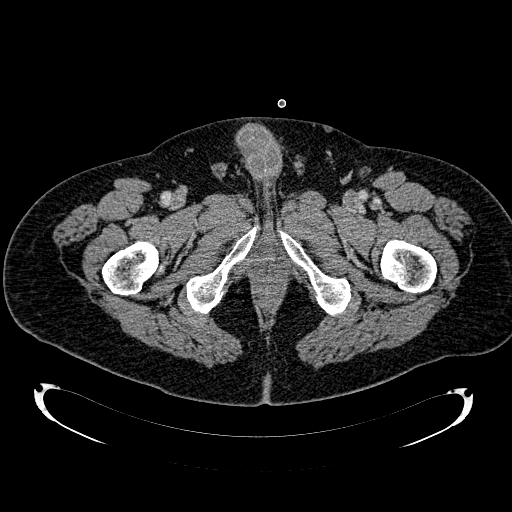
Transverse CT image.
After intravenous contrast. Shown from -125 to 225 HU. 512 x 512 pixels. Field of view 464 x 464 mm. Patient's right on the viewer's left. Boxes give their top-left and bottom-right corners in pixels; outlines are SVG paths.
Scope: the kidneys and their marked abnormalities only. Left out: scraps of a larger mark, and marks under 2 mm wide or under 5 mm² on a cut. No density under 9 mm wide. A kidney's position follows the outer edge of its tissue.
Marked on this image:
No kidney is on this slice, which lies about 24 cm below the level of the kidneys.